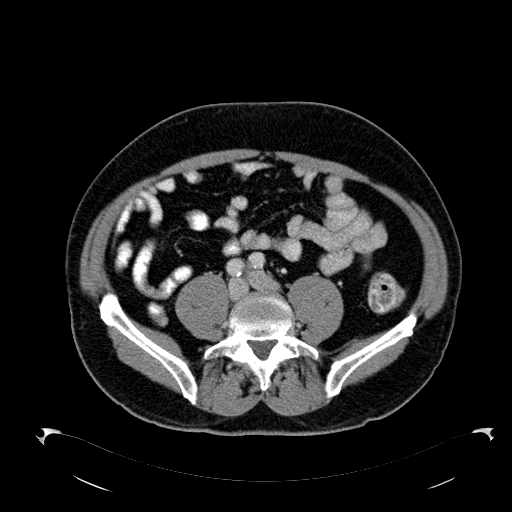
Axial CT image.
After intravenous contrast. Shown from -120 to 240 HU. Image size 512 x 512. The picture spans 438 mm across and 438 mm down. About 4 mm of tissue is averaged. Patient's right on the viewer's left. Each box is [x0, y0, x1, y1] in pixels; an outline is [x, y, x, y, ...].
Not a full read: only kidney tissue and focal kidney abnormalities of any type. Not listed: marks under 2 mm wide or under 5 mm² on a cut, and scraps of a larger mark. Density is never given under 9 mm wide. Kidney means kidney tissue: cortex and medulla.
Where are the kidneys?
No kidney is on this slice, which lies about 3 cm below the level of the kidneys.
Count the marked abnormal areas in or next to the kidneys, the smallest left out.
None.